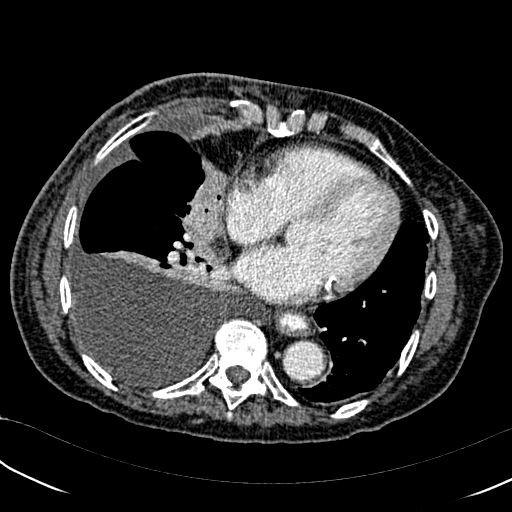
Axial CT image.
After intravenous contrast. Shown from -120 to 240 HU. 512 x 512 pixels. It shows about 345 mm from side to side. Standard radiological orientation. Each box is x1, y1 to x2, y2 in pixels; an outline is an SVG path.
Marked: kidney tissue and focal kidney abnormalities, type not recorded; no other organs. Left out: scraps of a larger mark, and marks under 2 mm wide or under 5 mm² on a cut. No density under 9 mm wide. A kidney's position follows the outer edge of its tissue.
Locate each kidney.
This slice is about 7 cm above the level of the kidney and shows no kidney.
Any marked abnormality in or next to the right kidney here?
No.
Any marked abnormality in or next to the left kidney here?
No.